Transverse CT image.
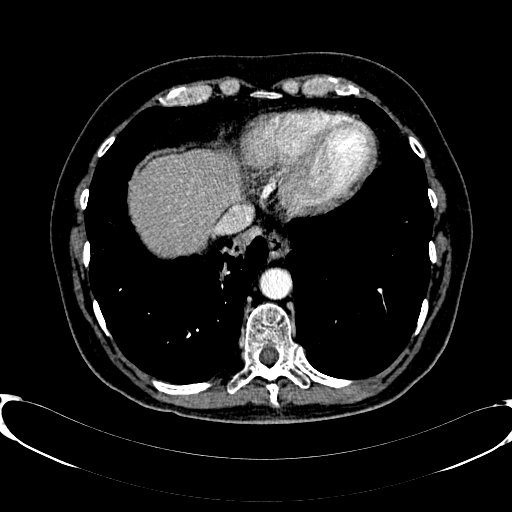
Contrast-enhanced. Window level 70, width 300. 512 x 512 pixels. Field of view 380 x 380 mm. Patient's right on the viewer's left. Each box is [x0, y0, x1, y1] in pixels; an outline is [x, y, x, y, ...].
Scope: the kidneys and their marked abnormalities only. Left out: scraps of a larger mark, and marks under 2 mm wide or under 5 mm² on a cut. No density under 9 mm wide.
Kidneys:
This slice is about 8 cm above the level of the kidneys and shows no kidney.